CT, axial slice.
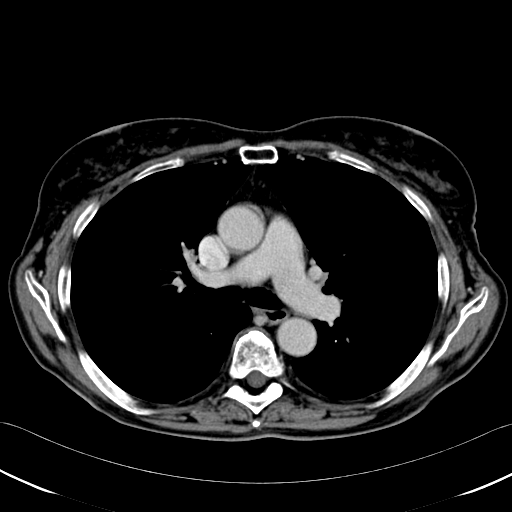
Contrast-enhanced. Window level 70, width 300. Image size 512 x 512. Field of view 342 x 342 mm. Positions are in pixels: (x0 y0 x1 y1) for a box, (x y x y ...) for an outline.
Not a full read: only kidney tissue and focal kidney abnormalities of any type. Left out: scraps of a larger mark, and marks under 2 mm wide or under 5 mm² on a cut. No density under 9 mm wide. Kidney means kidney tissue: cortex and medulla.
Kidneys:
This slice is about 16 cm above the level of the kidneys and shows no kidney.